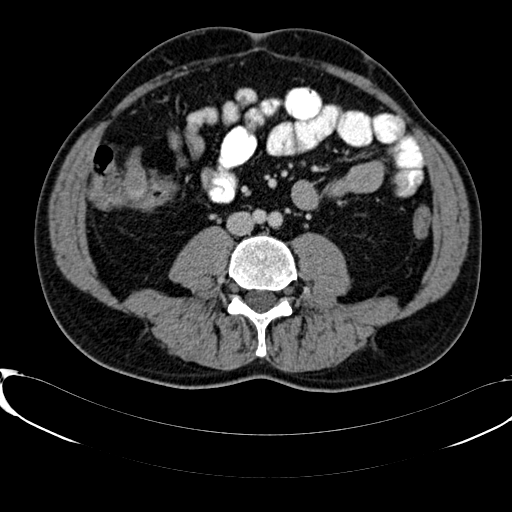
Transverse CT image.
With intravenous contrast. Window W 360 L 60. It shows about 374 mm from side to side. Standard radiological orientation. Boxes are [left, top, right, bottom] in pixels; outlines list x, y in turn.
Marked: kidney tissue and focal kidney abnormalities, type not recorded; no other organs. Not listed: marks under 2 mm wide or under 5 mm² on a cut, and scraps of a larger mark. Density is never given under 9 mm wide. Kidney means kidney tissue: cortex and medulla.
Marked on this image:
No kidney is on this slice, which lies less than 3 cm below the level of the kidneys.